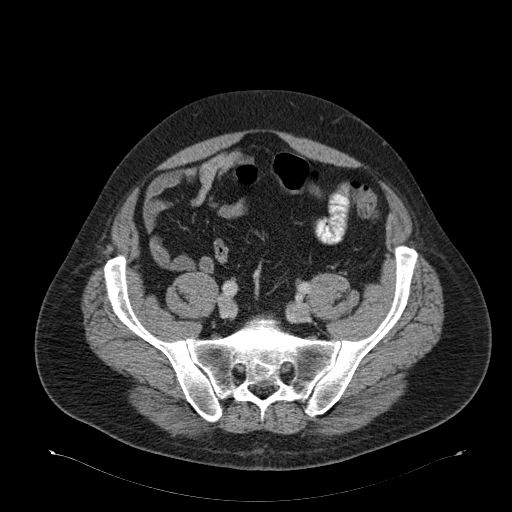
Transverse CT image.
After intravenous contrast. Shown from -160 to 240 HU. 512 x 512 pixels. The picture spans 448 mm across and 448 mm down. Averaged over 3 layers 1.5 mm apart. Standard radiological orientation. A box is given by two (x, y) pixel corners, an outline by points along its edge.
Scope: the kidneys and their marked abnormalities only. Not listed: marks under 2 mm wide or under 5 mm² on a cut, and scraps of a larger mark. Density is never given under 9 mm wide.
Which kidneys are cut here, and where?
The slice lies below the level of the kidneys, by about 11 cm; no kidney tissue is cut.
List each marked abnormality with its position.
None.